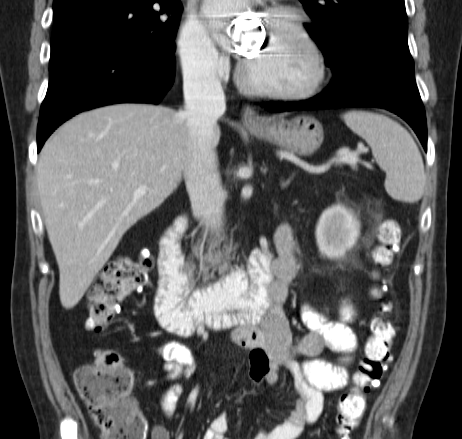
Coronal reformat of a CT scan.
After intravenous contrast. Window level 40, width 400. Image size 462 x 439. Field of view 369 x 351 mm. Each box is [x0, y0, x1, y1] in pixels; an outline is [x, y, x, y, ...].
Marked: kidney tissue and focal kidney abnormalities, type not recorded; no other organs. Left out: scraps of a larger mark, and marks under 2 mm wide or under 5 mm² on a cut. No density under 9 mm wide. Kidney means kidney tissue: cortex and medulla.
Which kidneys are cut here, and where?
No right kidney on this image. Left kidney tissue: outline [339, 203, 342, 203, 347, 208, 352, 210, 357, 216, 359, 222, 359, 233, 357, 245, 352, 247, 345, 253, 347, 254, 344, 259, 337, 262, 331, 261, 325, 257, 320, 251, 316, 238, 316, 230, 319, 218, 323, 212, 326, 209].
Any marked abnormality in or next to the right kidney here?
No.
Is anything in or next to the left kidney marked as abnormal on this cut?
Yes. Left renal focal abnormality, at [345, 247, 357, 255]; only its edge is cut here.